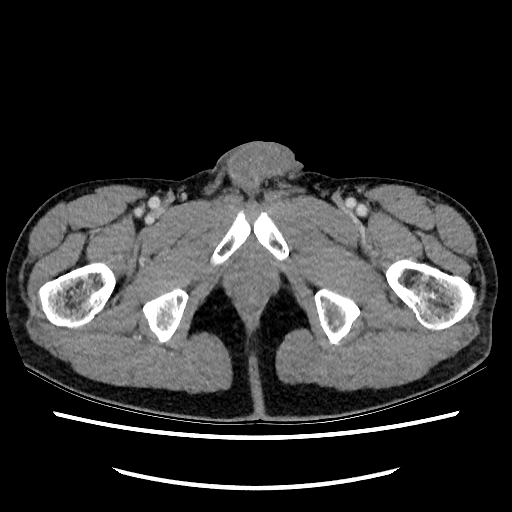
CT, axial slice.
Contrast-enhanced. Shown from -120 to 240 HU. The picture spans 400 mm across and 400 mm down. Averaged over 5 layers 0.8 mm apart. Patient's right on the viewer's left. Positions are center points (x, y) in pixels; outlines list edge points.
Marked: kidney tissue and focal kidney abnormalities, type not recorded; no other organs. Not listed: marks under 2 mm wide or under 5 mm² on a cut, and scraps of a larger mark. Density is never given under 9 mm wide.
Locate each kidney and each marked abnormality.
This slice is about 24 cm below the level of the kidneys and shows no kidney.